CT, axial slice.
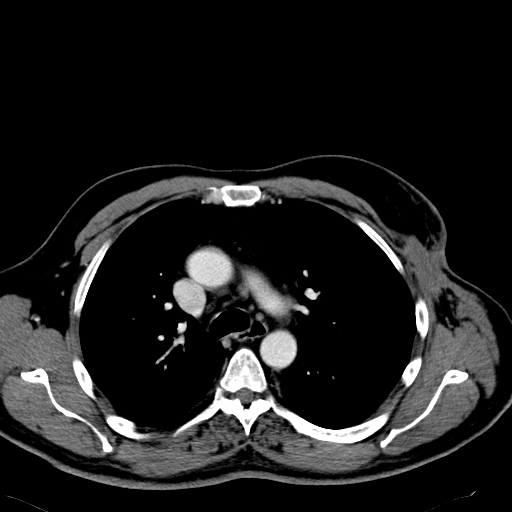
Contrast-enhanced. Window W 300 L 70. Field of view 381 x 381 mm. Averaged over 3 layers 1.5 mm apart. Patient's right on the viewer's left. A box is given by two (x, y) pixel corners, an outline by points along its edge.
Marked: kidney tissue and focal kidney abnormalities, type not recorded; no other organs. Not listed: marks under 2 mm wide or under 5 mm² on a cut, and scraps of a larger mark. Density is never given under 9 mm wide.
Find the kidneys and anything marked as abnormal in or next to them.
No kidney is on this slice, which lies about 17 cm above the level of the kidneys.